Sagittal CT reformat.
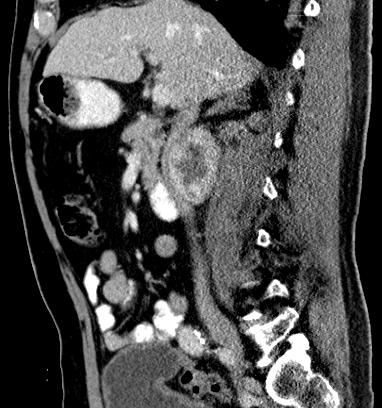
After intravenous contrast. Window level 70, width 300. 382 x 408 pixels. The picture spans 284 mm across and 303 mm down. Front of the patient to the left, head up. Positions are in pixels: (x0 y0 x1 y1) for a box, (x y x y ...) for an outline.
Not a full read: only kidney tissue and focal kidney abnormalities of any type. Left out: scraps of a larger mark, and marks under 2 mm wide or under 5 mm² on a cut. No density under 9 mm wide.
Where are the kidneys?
Right kidney tissue: (165 124 221 206), as outlined; it is close to the midline and possibly not kidney.
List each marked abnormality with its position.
No focal lesion is recorded in the right kidney on this cut.